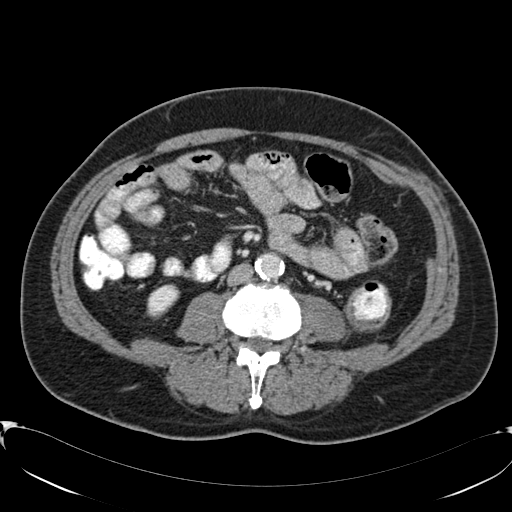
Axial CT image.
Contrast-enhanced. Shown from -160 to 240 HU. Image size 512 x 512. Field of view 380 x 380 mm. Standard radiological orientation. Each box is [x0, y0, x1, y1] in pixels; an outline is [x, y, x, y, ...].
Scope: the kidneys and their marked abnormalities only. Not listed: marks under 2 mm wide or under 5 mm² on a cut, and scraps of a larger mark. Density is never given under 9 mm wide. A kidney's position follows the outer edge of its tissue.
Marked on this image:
The right renal parenchyma is at [147, 284, 180, 316], at the level of its lower pole. No left kidney on this image.
The right kidney shows no marked focal lesion here.